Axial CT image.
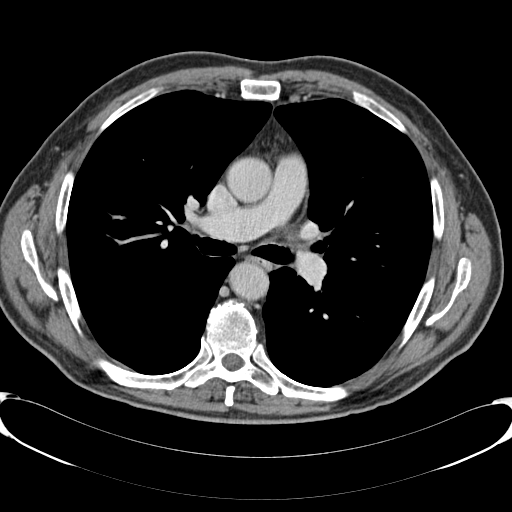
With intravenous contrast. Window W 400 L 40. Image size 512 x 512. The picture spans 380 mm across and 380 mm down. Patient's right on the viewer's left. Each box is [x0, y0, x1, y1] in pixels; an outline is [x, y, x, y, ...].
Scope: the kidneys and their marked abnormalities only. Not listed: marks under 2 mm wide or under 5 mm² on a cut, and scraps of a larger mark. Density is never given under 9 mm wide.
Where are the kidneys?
This slice is about 15 cm above the level of the kidneys and shows no kidney.
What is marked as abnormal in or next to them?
None.